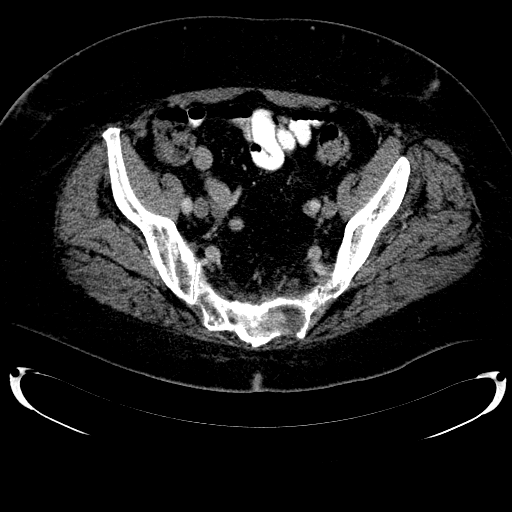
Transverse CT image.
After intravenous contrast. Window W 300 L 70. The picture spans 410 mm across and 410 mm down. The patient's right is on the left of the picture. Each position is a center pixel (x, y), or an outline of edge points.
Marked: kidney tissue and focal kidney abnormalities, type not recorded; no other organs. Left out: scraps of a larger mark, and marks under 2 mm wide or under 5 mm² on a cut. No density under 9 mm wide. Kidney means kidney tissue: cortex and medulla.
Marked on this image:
This slice is about 9 cm below the level of the kidney and shows no kidney.